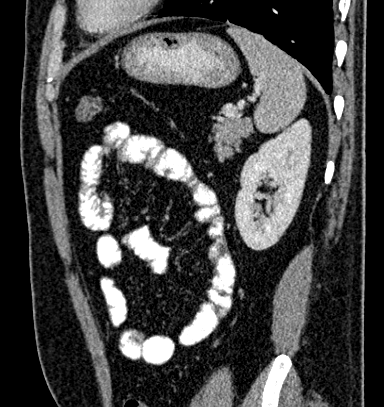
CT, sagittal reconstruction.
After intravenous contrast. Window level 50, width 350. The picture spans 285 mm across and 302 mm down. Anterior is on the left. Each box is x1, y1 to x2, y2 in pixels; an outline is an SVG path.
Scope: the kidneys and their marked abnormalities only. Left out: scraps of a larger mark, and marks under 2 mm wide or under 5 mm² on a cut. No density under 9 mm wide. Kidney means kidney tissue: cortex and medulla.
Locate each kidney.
Left kidney x1=233 y1=119 x2=313 y2=254.
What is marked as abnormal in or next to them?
The left kidney shows no marked abnormality here.